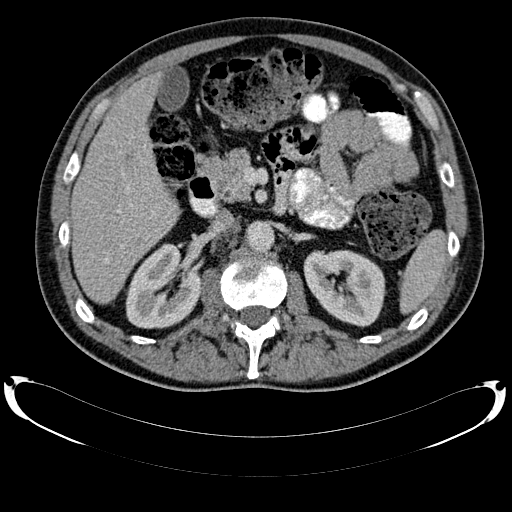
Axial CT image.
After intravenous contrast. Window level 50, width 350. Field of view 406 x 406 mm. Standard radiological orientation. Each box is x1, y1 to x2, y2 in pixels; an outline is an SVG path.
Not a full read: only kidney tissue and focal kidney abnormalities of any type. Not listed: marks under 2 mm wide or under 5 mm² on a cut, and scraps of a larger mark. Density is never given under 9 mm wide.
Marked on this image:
Right kidney tissue: x1=124 y1=243 x2=203 y2=330; the slice crosses its middle third. Left kidney x1=302 y1=248 x2=387 y2=328.
No focal lesion is recorded in either kidney on this cut.